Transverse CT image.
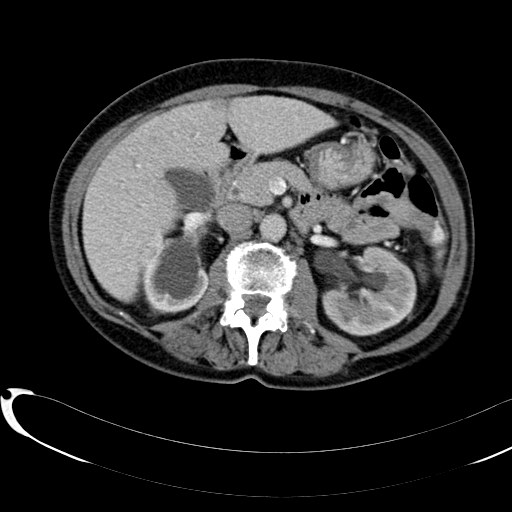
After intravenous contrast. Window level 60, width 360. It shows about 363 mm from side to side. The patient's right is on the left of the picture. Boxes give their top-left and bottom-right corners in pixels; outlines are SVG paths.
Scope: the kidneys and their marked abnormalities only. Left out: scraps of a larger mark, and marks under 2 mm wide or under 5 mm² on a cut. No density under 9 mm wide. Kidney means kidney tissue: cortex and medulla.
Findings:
Right kidney tissue: outline M154 239H159L161 245L163 246L161 250V257L158 270L155 276V284L161 291L170 293L175 298L184 297L191 293L194 289L196 285L197 273L202 269L207 274L208 286L205 293L195 303L192 304L189 309L175 312H163L162 310L153 306L146 296L144 282L145 252L149 243Z. Left kidney tissue: outline M368 247H379L383 250L391 251L400 261L403 262L412 271L416 284V299L412 312L402 322L390 327L389 329L382 331L381 333L371 334L370 336H355L354 334L347 333L346 331L340 329L335 323L331 322L324 313L322 295L324 292L329 291L330 289H337L338 291L347 292L352 299L359 300L360 292L362 289H368L369 291L374 292H378L381 290L385 282V278L381 274L368 268L364 262V251Z; the slice crosses its mid portion.
No abnormality is recorded in either kidney on this cut.